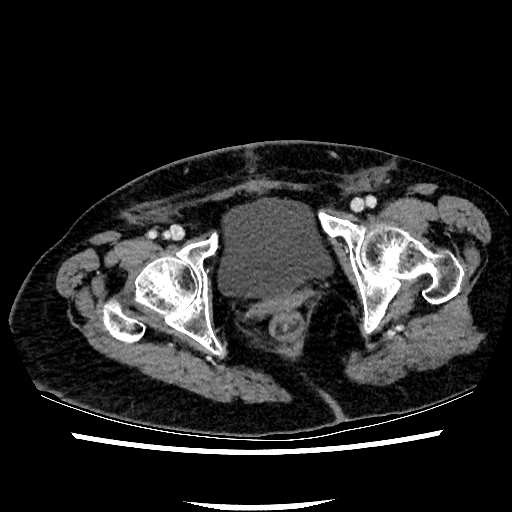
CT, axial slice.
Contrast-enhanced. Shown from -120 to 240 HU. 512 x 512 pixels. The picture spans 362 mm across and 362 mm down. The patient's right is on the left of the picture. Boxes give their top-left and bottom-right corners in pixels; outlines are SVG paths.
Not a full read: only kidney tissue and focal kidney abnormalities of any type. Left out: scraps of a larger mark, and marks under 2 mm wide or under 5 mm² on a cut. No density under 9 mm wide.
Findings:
The slice lies below the level of the kidneys, by about 16 cm; no kidney tissue is cut.